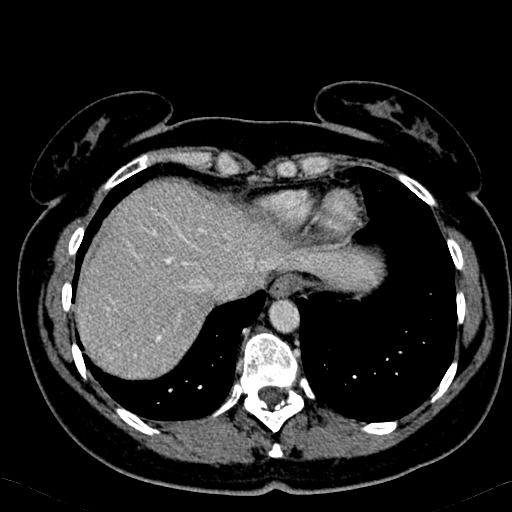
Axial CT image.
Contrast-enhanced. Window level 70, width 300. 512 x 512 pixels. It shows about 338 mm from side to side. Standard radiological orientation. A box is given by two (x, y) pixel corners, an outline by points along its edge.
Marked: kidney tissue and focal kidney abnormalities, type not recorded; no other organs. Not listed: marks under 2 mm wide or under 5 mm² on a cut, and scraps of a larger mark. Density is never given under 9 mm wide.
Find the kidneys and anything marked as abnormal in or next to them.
The slice lies above the level of the kidneys, by roughly 3 cm; no kidney tissue is cut.